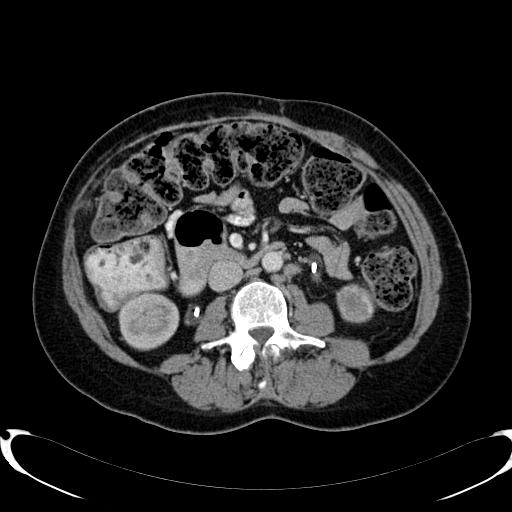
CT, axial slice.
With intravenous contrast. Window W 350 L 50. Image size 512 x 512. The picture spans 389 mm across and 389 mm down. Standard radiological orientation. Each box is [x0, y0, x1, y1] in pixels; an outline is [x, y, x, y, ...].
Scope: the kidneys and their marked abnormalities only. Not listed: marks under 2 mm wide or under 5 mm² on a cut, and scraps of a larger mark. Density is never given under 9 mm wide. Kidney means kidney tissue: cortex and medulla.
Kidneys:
Right kidney tissue: [118, 292, 181, 350], cut through its lower pole. Left kidney [335, 282, 377, 326], cut through its lower pole.
No focal abnormality is marked in either kidney on this image.